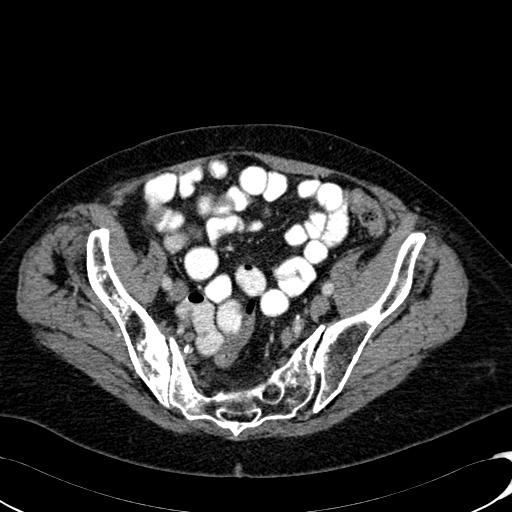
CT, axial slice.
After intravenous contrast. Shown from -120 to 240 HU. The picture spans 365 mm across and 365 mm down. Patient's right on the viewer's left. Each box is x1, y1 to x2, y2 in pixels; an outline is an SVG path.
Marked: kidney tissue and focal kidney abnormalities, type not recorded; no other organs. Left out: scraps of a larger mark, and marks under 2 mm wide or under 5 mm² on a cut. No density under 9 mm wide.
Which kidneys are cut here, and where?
No kidney is on this slice, which lies roughly 8 cm below the level of the kidneys.
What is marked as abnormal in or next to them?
None.